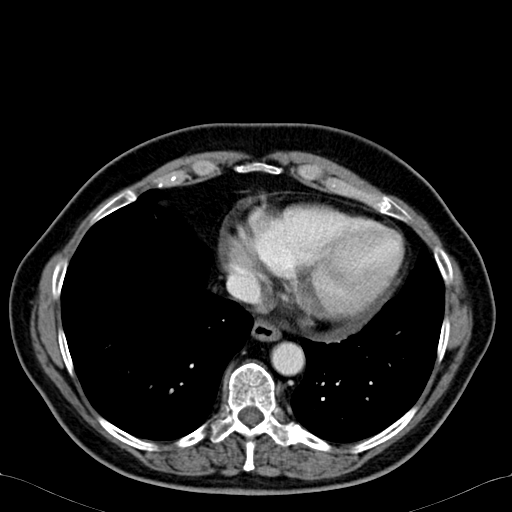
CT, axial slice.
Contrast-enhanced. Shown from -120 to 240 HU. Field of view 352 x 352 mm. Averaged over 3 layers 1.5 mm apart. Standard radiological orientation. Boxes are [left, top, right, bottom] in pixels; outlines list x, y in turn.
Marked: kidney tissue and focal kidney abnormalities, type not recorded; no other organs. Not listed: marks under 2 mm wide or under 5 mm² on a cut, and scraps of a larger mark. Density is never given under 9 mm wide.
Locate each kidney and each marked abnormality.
No kidney is on this slice, which lies about 8 cm above the level of the kidney.